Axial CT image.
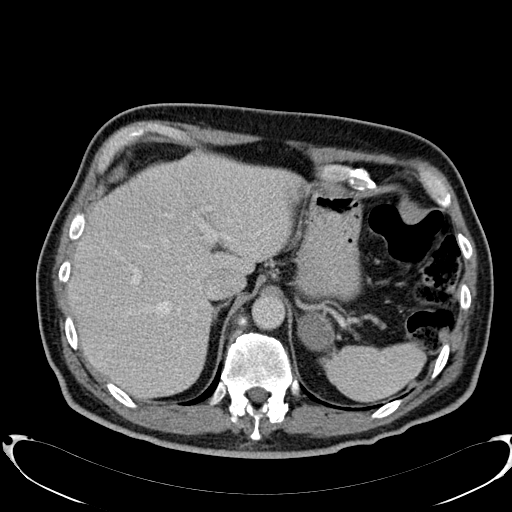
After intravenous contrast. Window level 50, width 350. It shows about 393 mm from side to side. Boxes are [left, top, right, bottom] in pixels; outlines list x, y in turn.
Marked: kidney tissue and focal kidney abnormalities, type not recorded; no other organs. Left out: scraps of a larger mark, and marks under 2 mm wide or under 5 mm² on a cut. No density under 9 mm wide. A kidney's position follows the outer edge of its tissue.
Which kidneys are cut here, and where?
No kidney is on this slice, which lies about 3 cm above the level of the kidneys.
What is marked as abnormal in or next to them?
None.